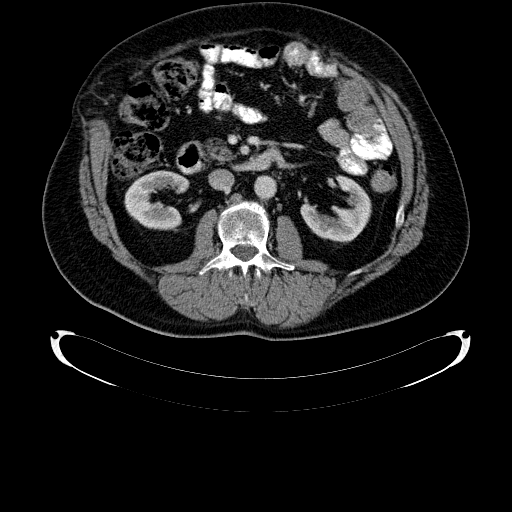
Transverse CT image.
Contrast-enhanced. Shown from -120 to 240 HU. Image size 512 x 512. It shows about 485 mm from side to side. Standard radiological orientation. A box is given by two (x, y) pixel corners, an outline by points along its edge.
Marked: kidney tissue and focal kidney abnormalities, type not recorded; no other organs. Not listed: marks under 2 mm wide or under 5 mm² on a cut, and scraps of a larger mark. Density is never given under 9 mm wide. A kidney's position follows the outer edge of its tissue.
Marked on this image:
Right kidney (123, 169)-(190, 231), cut through its interpolar region. The left renal parenchyma is at (299, 174)-(373, 244), at the level of its interpolar region.
No focal abnormality is recorded in either kidney on this cut.